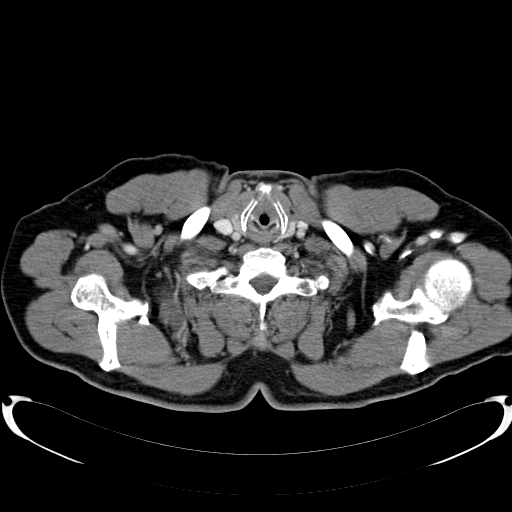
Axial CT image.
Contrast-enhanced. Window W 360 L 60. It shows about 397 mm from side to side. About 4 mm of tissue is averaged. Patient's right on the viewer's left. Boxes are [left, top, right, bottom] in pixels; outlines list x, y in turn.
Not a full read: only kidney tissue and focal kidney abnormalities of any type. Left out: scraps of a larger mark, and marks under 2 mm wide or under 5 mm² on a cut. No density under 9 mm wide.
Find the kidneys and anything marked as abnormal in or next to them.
This slice is about 28 cm above the level of the kidneys and shows no kidney.